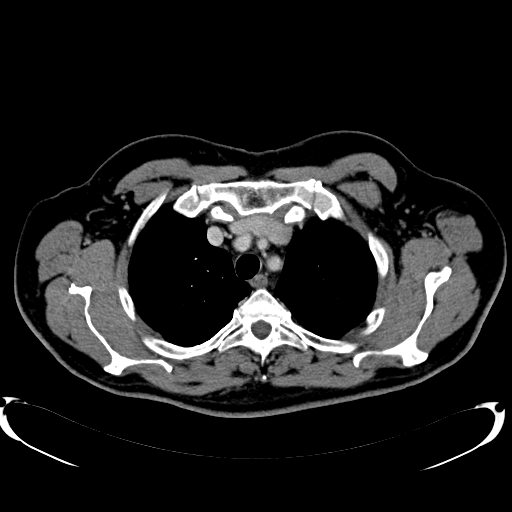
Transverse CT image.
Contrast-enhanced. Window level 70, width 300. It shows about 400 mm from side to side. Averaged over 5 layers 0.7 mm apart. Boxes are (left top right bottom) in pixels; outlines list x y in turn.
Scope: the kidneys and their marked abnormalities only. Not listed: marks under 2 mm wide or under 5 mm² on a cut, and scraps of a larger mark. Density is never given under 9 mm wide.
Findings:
The slice lies above the level of the kidneys, by about 19 cm; no kidney tissue is cut.